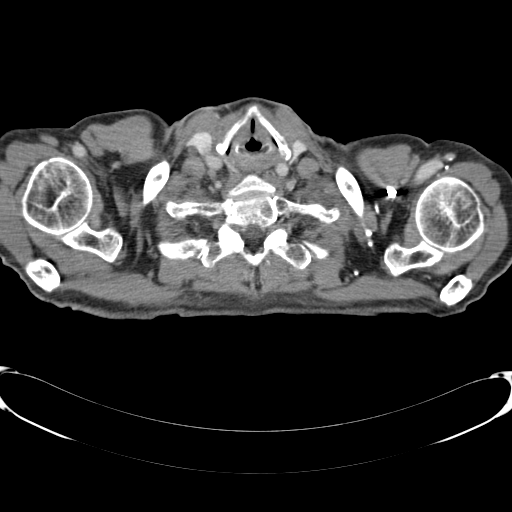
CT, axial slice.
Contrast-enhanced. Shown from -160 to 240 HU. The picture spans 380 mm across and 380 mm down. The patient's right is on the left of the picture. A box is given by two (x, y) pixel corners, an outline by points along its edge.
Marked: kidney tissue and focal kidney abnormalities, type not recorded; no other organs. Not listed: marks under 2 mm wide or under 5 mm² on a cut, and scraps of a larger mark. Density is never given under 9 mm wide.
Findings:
This slice is about 27 cm above the level of the kidneys and shows no kidney.